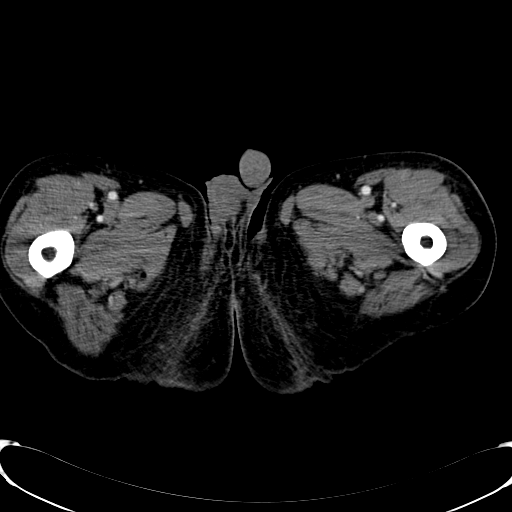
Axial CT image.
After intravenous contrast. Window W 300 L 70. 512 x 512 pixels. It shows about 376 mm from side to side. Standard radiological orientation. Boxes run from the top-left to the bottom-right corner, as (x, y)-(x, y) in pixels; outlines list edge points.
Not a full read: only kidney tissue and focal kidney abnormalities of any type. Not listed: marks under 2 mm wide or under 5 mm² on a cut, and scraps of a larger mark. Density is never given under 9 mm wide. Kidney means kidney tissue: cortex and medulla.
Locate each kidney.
This slice is roughly 25 cm below the level of the kidneys and shows no kidney.
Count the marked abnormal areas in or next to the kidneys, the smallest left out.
None.